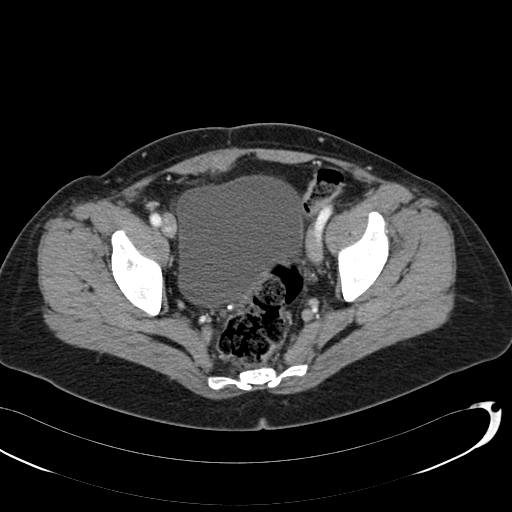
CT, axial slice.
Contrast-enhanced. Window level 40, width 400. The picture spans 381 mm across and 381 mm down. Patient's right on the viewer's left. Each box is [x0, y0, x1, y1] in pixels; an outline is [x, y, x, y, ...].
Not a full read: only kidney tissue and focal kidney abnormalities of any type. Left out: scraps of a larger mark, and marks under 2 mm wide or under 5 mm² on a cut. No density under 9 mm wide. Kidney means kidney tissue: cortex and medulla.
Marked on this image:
This slice is roughly 11 cm below the level of the kidneys and shows no kidney.